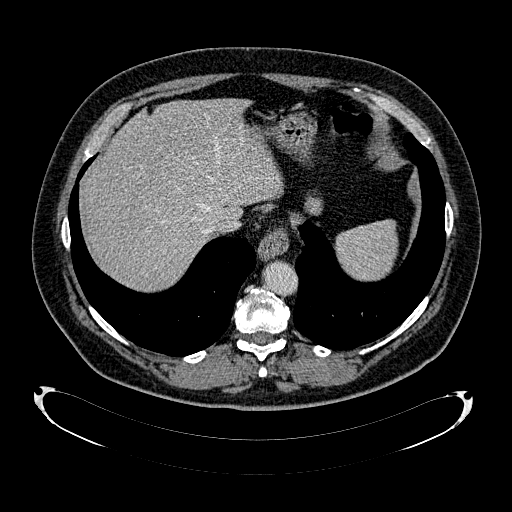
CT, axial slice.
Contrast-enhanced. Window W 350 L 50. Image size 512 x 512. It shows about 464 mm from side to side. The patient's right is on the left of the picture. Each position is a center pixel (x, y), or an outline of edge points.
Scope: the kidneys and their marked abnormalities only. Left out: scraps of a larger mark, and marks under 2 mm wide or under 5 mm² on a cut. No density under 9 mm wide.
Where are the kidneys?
This slice is about 5 cm above the level of the kidneys and shows no kidney.
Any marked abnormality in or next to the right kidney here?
No.
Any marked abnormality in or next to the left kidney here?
No.